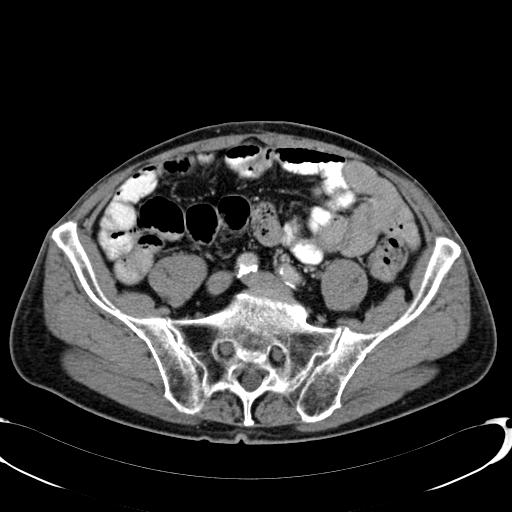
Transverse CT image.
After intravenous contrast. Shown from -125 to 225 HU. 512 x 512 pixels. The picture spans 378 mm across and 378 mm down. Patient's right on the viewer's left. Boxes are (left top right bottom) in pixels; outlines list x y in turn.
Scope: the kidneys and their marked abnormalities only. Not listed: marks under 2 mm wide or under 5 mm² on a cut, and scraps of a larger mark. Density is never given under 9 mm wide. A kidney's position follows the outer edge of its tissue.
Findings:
No kidney is on this slice, which lies about 4 cm below the level of the kidneys.